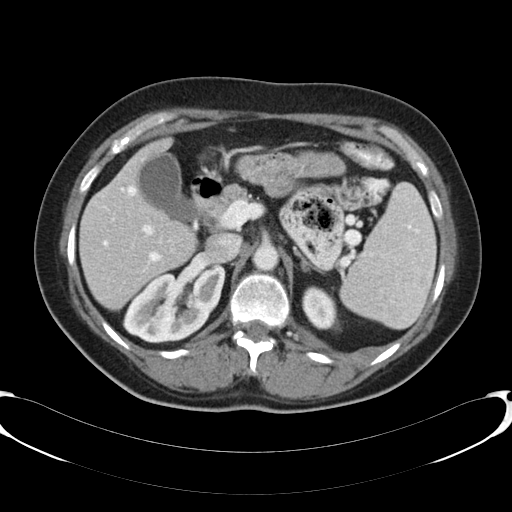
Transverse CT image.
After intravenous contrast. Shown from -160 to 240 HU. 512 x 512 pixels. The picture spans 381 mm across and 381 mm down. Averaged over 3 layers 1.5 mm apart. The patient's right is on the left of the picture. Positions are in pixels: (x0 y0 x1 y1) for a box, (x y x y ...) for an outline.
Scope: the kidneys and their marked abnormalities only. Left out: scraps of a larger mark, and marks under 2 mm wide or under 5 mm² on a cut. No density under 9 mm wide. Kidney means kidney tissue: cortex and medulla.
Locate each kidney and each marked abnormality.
The right renal parenchyma is at (122 264 227 345), cut through its mid portion. Left kidney (300 286 337 331); the slice crosses its upper pole.
No focal abnormality is marked in either kidney on this image.